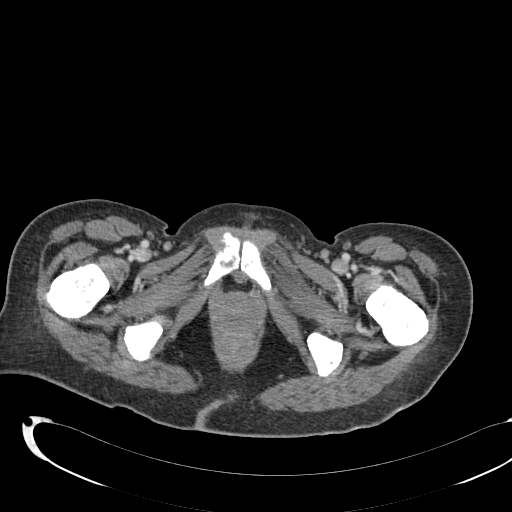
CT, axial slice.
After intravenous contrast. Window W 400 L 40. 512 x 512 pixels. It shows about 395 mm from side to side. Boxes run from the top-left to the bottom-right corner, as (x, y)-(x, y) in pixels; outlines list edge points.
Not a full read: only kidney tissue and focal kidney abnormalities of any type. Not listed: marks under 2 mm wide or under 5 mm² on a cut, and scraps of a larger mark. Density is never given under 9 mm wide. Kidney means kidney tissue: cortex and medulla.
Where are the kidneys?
The slice lies below the level of the kidneys, by roughly 17 cm; no kidney tissue is cut.
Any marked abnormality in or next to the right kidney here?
No.
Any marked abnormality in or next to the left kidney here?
No.